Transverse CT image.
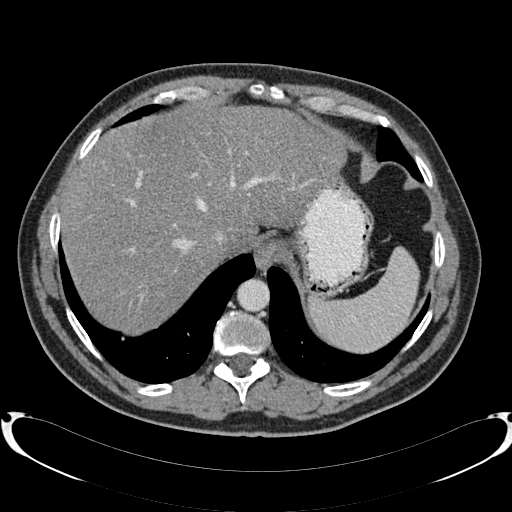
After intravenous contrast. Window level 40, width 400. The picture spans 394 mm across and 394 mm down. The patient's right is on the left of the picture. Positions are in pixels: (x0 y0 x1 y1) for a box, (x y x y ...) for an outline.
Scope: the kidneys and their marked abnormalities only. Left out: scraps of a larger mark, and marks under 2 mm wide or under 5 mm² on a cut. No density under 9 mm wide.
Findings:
No kidney is on this slice, which lies roughly 4 cm above the level of the kidneys.